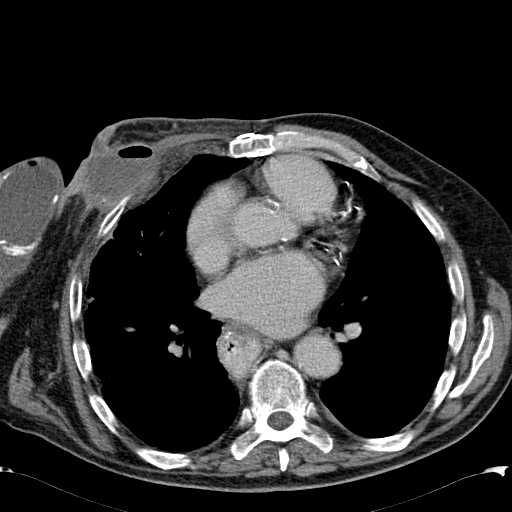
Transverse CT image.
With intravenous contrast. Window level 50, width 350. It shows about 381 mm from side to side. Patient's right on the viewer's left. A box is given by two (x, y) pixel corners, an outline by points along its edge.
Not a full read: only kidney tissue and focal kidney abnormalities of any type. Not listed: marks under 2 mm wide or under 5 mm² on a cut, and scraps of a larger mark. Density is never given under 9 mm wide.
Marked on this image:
This slice is about 12 cm above the level of the kidneys and shows no kidney.